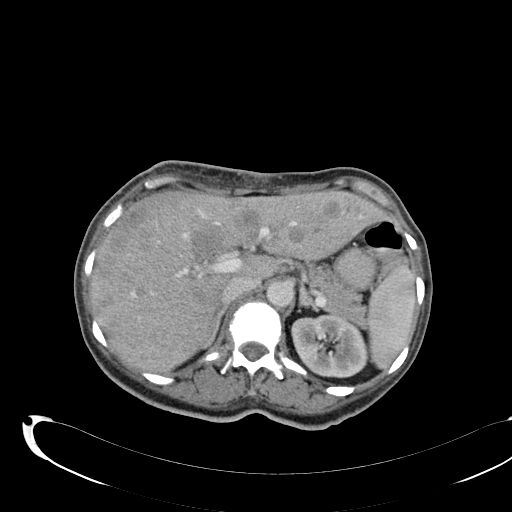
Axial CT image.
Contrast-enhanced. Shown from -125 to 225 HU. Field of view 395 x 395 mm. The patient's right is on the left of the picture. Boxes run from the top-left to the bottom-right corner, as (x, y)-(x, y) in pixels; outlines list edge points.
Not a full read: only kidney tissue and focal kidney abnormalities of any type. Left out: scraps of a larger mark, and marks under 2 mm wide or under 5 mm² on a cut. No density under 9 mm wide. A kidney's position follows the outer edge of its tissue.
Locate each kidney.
No right kidney on this image. Left kidney tissue: (290, 313)-(368, 379).
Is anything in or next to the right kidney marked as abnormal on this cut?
No.
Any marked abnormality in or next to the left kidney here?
No. No lesion is recorded in the left kidney on this cut.